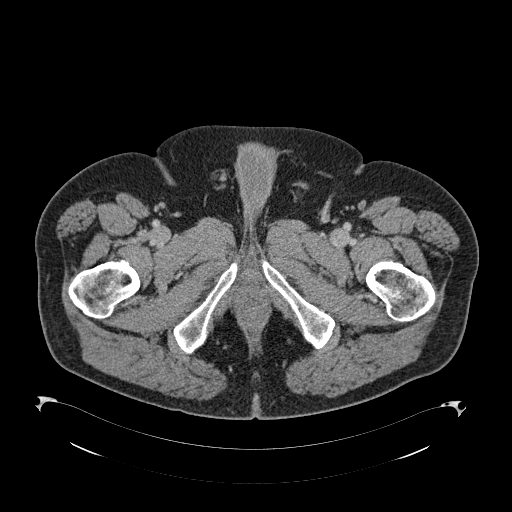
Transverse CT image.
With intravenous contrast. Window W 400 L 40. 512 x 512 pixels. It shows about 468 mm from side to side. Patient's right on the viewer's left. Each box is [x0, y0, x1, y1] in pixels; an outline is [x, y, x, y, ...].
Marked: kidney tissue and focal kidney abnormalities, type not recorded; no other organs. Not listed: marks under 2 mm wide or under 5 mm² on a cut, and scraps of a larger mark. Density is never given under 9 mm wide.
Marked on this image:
No kidney is on this slice, which lies roughly 26 cm below the level of the kidneys.